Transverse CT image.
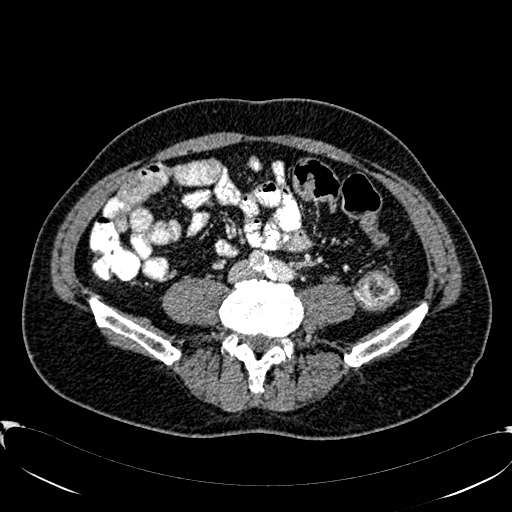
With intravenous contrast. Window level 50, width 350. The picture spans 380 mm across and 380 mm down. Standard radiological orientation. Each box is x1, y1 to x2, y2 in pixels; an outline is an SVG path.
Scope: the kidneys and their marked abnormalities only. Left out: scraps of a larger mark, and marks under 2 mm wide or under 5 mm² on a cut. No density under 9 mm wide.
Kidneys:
No kidney is on this slice, which lies roughly 3 cm below the level of the kidney.